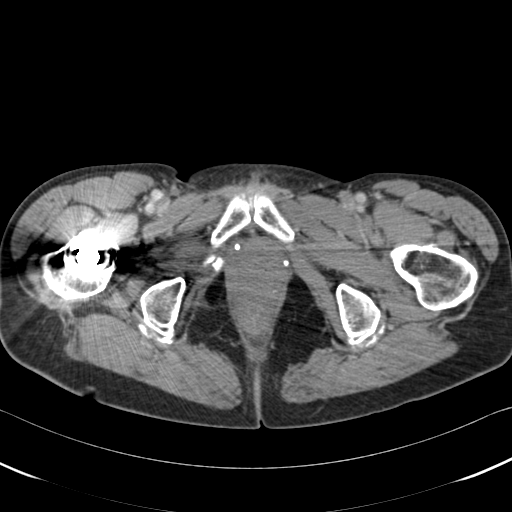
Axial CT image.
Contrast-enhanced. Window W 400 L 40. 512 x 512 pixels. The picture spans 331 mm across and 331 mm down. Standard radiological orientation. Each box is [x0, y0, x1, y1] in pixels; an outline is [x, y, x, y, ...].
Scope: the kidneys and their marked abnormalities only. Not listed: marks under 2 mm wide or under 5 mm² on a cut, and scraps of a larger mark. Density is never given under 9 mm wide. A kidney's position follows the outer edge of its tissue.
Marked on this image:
This slice is about 14 cm below the level of the kidneys and shows no kidney.